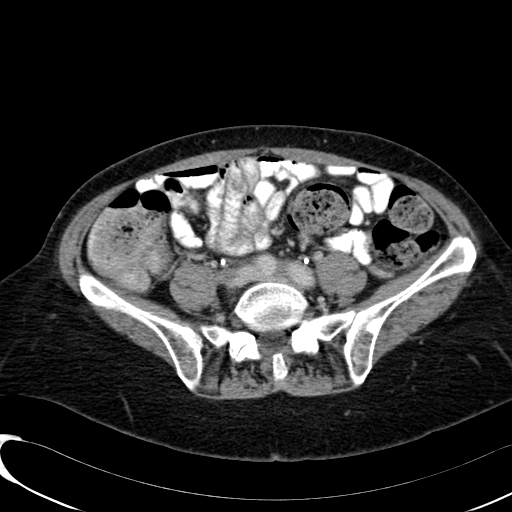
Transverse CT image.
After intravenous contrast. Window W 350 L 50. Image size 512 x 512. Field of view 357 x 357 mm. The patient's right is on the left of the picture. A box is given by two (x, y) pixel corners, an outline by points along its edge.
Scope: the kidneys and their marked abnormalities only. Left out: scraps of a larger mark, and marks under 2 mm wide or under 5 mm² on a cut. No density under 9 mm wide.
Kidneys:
The slice lies below the level of the kidneys, by roughly 5 cm; no kidney tissue is cut.